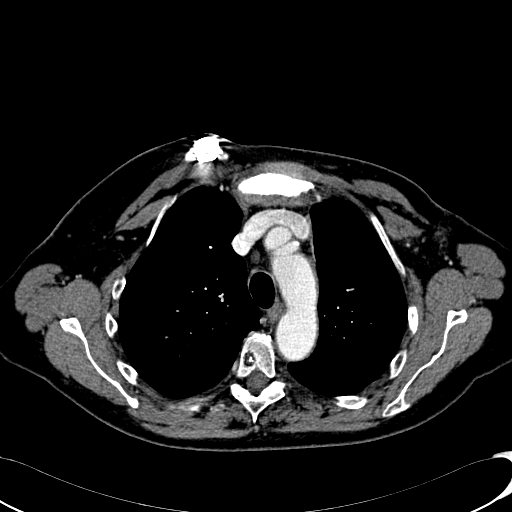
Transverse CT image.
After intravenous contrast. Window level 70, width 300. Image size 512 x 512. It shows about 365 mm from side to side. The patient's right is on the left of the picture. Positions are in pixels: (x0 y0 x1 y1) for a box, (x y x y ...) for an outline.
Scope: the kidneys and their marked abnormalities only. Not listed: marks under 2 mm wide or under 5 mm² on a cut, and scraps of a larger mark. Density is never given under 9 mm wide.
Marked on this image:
No kidney is on this slice, which lies roughly 17 cm above the level of the kidneys.